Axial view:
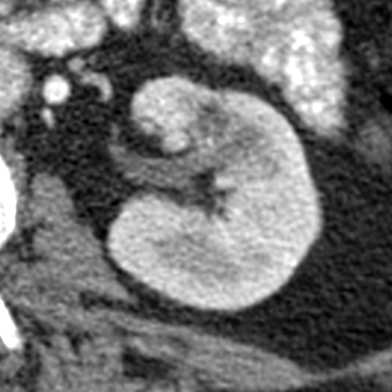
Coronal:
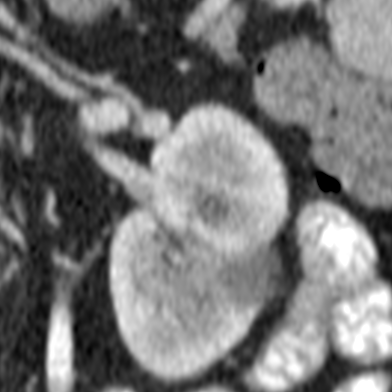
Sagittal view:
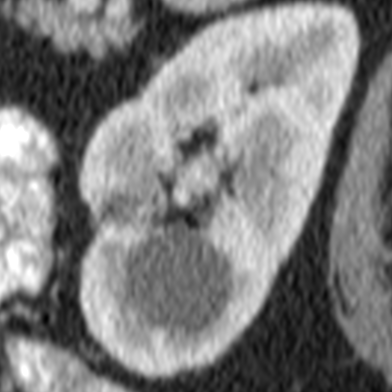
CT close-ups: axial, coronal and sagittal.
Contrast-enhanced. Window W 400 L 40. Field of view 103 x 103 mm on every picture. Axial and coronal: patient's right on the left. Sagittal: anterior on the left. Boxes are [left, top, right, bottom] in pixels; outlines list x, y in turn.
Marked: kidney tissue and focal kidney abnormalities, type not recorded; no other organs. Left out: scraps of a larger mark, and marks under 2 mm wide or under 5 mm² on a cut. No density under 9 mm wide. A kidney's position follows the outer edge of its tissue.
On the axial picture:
Left kidney [106, 72, 324, 313], cut through its mid portion.
- The left kidney has a lesion of 9 by 9 mm, anterior part, at [194, 100, 230, 139].
- Left renal lesion, at [230, 127, 260, 155]; only its edge is cut here.
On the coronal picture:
Left kidney tissue: outline [203, 105, 213, 105, 236, 112, 265, 137, 281, 163, 286, 187, 286, 208, 279, 226, 278, 238, 268, 250, 249, 252, 235, 261, 221, 263, 215, 269, 207, 272, 209, 278, 221, 283, 222, 293, 230, 301, 240, 307, 253, 303, 262, 304, 249, 328, 226, 354, 205, 368, 187, 375, 154, 376, 136, 360, 119, 329, 110, 290, 110, 254, 116, 231, 138, 203, 147, 196, 153, 186, 153, 156, 158, 139, 170, 131, 189, 110].
- The left kidney has a lesion of 9 by 8 mm, at [194, 192, 230, 225].
- The left kidney has a lesion of 21 by 16 mm, lateral part, at [204, 249, 286, 309].
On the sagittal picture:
Left kidney tissue: [77, 0, 364, 381].
- The left kidney has a lesion of 10 by 8 mm, anterior part, at [100, 193, 141, 225].
- 31 by 30 mm lesion of the left kidney, lower pole, at [118, 221, 235, 335].
The lesion at [194, 100, 230, 139] (axial), [194, 192, 230, 225] (coronal) and [100, 193, 141, 225] (sagittal) is one and the same: left kidney, anterior part, at the junction of the lower pole and mid portion, 8 x 10 x 8 mm (transverse x AP x craniocaudal).